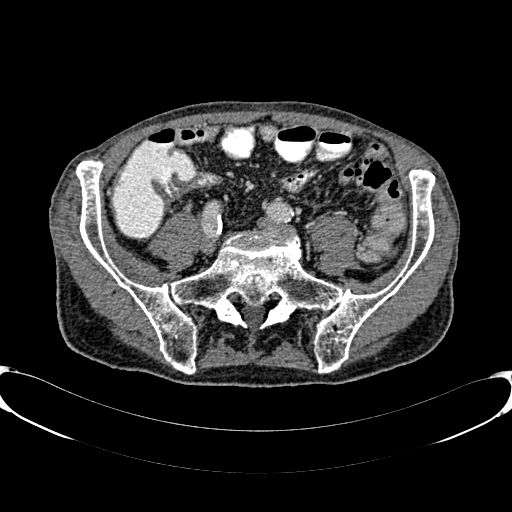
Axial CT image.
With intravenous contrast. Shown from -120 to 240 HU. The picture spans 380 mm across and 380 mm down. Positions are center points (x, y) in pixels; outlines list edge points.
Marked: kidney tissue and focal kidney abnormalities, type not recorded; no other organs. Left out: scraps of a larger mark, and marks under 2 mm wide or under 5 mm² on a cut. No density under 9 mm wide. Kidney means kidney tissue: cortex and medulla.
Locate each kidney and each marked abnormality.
No kidney is on this slice, which lies roughly 9 cm below the level of the kidneys.